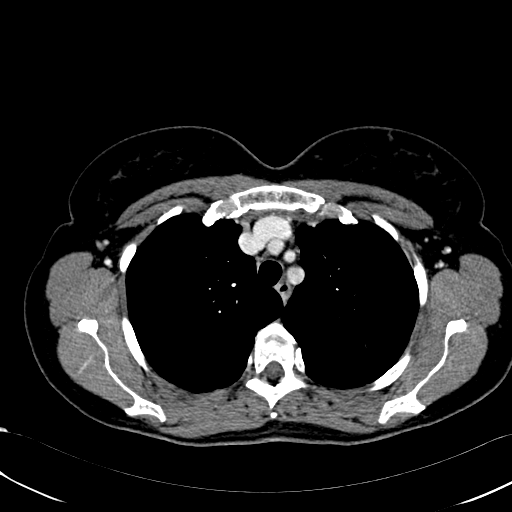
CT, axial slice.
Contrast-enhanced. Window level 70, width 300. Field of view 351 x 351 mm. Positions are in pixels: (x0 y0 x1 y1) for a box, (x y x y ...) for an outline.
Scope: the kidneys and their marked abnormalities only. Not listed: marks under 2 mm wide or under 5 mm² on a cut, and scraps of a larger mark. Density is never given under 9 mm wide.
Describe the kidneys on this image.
The slice lies above the level of the kidneys, by roughly 18 cm; no kidney tissue is cut.